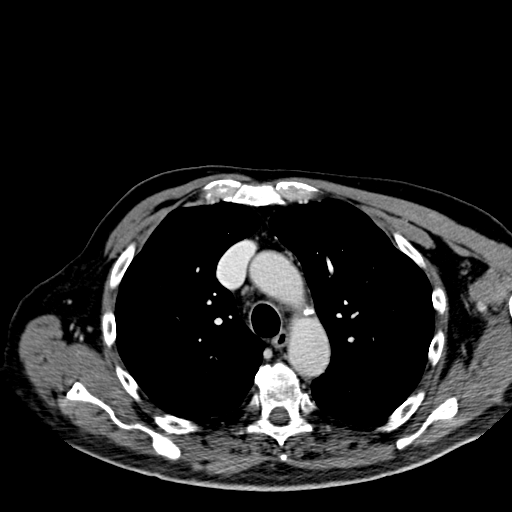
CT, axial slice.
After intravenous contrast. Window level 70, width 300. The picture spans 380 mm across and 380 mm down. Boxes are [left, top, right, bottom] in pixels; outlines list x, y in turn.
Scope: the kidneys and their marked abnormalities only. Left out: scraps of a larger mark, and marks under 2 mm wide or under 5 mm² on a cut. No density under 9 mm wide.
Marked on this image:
No kidney is on this slice, which lies roughly 19 cm above the level of the kidney.